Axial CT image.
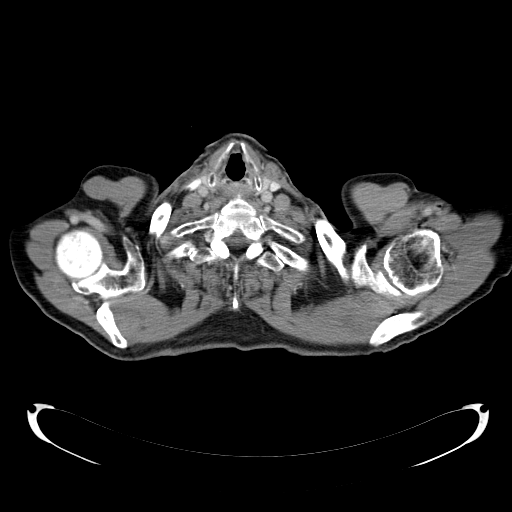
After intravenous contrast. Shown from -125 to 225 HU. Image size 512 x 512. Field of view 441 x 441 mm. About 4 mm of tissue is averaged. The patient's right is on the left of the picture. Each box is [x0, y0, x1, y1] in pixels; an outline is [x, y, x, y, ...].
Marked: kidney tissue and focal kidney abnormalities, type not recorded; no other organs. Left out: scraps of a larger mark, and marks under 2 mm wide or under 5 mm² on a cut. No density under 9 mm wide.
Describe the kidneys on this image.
This slice is roughly 27 cm above the level of the kidneys and shows no kidney.